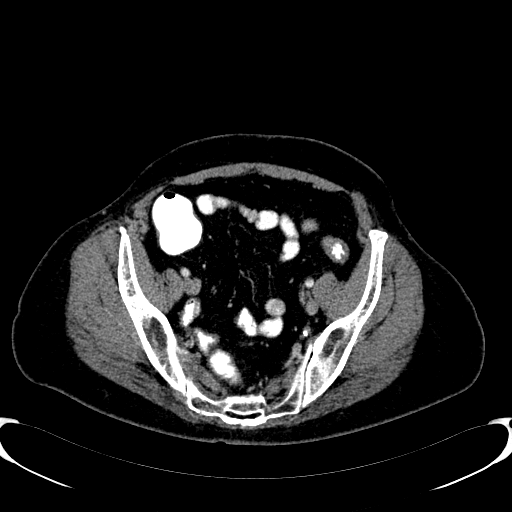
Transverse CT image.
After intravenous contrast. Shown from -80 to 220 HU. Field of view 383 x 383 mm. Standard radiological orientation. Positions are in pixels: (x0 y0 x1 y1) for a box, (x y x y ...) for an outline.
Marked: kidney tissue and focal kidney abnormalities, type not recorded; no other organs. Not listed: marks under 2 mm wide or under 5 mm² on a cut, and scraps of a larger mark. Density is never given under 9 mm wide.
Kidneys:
No kidney is on this slice, which lies roughly 9 cm below the level of the kidneys.